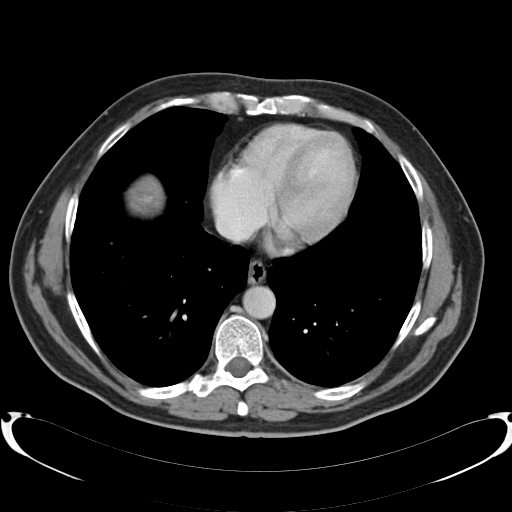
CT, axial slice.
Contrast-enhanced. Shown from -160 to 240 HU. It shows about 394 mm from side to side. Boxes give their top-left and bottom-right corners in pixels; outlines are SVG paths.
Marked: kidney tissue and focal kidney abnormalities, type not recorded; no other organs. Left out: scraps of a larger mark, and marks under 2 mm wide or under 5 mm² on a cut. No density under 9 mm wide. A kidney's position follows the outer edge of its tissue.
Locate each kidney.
No kidney is on this slice, which lies about 8 cm above the level of the kidneys.
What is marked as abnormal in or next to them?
None.